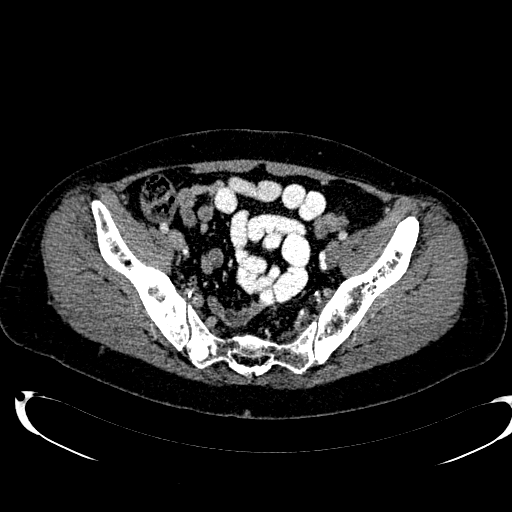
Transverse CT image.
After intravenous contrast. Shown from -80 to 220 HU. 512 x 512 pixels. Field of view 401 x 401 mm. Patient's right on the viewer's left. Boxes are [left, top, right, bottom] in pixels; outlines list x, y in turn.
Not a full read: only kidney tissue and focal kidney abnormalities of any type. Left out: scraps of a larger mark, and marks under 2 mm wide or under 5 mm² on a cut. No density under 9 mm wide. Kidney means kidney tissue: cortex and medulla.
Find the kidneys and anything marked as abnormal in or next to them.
This slice is roughly 7 cm below the level of the kidneys and shows no kidney.